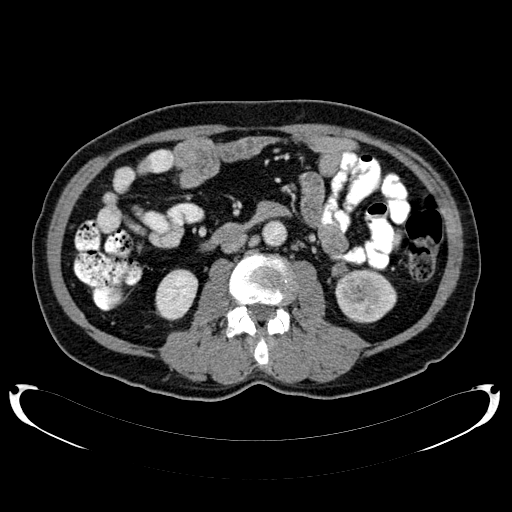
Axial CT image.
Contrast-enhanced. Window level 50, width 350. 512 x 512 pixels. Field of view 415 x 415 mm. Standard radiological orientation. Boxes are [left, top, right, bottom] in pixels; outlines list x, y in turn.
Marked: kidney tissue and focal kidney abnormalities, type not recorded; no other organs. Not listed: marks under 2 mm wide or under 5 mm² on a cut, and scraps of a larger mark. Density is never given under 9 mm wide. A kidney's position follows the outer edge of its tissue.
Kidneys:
Right kidney [155, 268, 199, 320], cut through its lower pole. Left kidney tissue: [334, 268, 399, 324], at the level of its lower pole.
No focal abnormality is marked in either kidney on this image.